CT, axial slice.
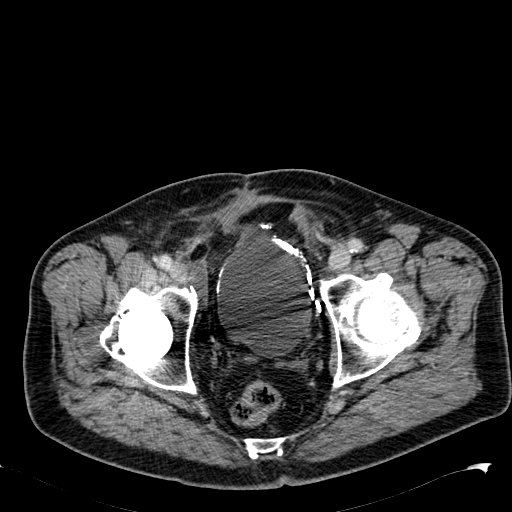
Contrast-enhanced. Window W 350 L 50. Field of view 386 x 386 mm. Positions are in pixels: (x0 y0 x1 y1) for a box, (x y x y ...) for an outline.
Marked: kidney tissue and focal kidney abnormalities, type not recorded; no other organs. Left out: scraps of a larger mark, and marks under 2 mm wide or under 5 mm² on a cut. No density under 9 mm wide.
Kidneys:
The slice lies below the level of the kidney, by about 13 cm; no kidney tissue is cut.